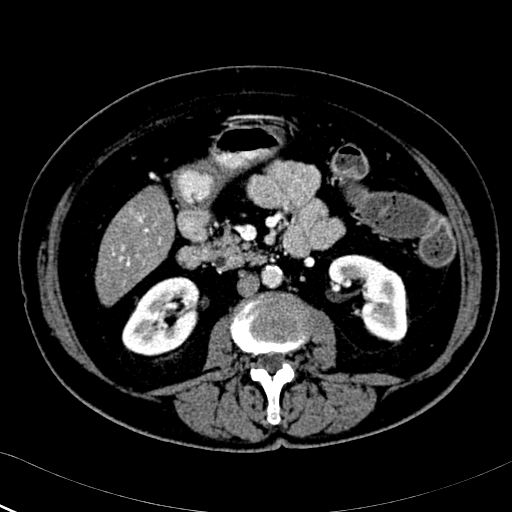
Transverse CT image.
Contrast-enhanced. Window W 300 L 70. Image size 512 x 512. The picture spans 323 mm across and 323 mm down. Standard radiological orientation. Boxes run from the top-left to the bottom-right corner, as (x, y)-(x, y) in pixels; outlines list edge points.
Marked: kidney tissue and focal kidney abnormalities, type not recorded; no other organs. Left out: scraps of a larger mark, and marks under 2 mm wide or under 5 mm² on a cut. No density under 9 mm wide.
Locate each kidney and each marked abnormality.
Right kidney tissue: (120, 276)-(199, 356). Left kidney (328, 254)-(409, 342); the slice crosses its interpolar region.
No focal abnormality is marked in either kidney on this image.